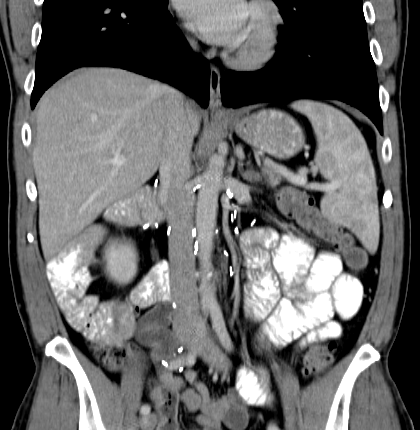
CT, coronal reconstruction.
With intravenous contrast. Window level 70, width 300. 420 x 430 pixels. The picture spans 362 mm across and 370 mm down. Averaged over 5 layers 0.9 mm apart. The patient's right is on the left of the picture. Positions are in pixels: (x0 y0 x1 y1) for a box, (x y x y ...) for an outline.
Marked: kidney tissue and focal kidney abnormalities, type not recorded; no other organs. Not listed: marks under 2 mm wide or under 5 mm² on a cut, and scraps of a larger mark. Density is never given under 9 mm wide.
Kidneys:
The right renal parenchyma is at (101 236 140 287). The left kidney is not seen on this cut.
No focal abnormality is marked in the right kidney on this image.